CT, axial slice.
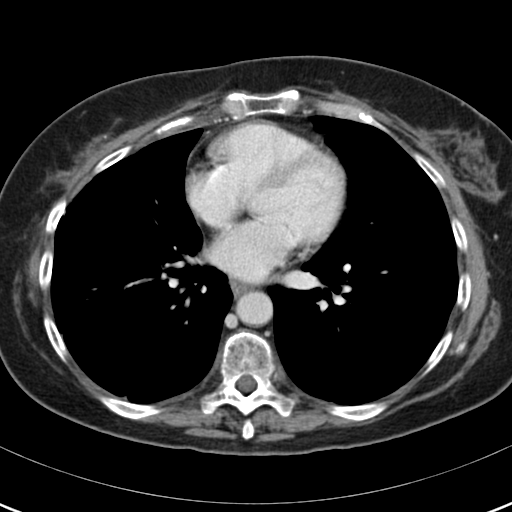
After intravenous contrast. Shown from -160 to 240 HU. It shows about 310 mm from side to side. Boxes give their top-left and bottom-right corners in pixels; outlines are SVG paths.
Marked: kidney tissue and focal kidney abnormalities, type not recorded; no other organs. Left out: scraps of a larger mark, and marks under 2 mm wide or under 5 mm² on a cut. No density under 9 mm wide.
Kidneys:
This slice is roughly 9 cm above the level of the kidneys and shows no kidney.